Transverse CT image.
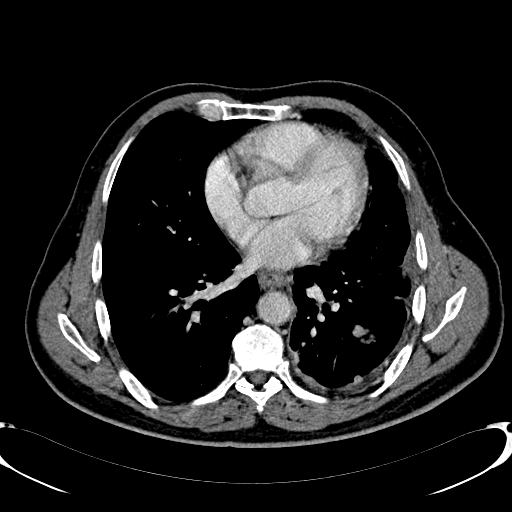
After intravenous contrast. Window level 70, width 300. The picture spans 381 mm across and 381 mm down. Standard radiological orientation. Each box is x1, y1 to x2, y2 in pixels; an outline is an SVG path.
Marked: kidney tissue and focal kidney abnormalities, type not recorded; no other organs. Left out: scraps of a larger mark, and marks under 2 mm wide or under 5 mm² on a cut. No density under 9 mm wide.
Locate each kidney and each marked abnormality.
No kidney is on this slice, which lies about 12 cm above the level of the kidneys.